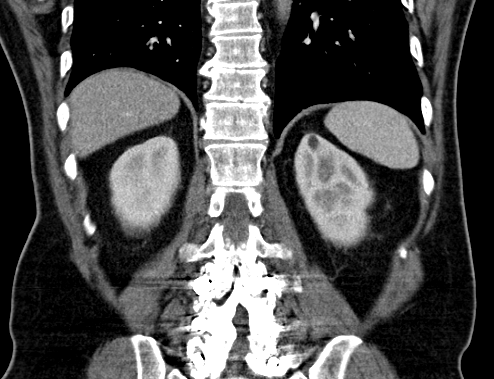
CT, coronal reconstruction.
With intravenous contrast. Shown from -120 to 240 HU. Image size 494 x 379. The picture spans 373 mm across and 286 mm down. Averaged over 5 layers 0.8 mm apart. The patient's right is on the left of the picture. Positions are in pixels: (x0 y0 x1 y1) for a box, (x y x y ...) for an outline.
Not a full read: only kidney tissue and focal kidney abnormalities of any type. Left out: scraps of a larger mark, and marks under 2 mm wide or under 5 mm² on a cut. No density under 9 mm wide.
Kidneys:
Right kidney (107 134 182 233). Left kidney tissue: outline (307 133 311 133 307 141 312 149 315 149 320 143 317 135 326 139 354 159 365 173 370 184 370 187 372 189 372 204 370 208 369 229 362 239 355 244 345 246 327 240 322 235 305 206 297 183 295 171 295 157 301 140 303 136).
The left kidney has a focal abnormality of 11 mm, upper pole, at (306 134 321 151).
The right kidney shows no marked focal abnormality here.